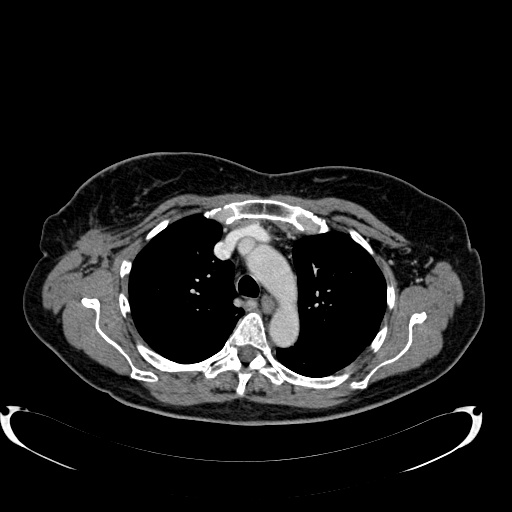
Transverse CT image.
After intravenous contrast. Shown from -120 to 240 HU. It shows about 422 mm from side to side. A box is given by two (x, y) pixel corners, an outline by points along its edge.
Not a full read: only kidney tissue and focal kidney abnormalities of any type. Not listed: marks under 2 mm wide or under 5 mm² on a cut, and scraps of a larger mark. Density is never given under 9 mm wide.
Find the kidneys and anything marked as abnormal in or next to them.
No kidney is on this slice, which lies about 17 cm above the level of the kidneys.